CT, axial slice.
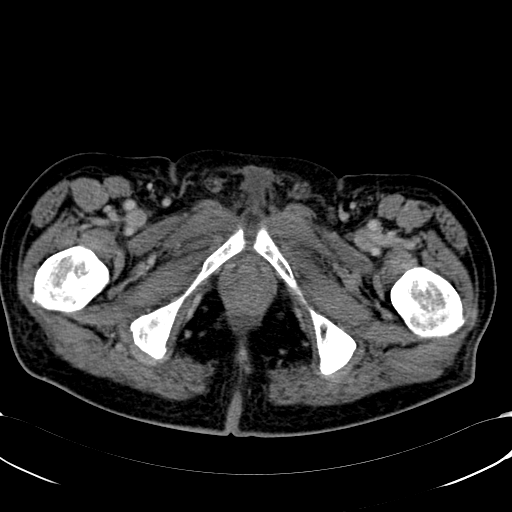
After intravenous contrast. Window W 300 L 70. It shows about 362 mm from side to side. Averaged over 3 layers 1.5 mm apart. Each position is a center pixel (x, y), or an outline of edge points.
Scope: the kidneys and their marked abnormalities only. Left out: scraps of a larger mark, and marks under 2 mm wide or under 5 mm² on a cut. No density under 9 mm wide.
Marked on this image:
No kidney is on this slice, which lies about 21 cm below the level of the kidneys.